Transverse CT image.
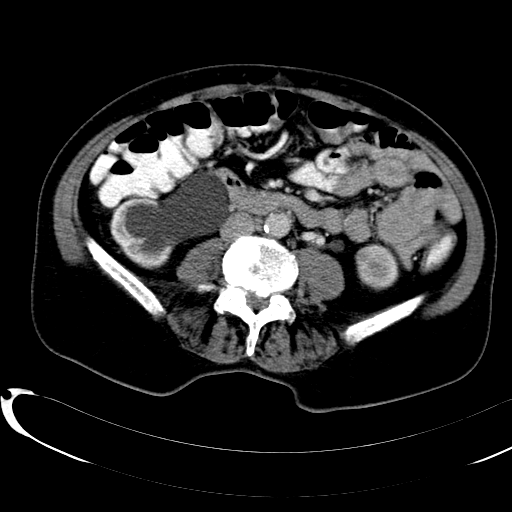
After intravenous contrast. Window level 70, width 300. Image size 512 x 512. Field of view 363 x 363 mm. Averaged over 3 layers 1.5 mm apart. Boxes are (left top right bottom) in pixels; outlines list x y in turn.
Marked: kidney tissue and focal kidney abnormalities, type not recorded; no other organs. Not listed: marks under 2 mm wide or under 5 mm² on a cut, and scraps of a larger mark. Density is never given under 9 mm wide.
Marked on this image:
Right kidney tissue: outline (130 199 149 199 156 201 158 205 156 206 142 204 133 209 128 216 129 230 135 234 142 235 145 237 142 242 142 246 144 249 147 251 160 251 162 247 173 248 169 252 166 259 161 264 154 267 143 265 133 260 123 246 113 238 111 232 113 214 118 208 125 203 124 202 129 201). Left kidney tissue: outline (372 244 381 245 382 247 390 251 394 255 396 263 398 264 398 279 391 288 385 289 384 291 375 291 369 286 362 284 360 279 358 278 357 260 359 260 365 253 364 250 362 248), cut through its lower pole.
Lesion of the left kidney, at (354 248 366 261); seen only at its margin on this cut.